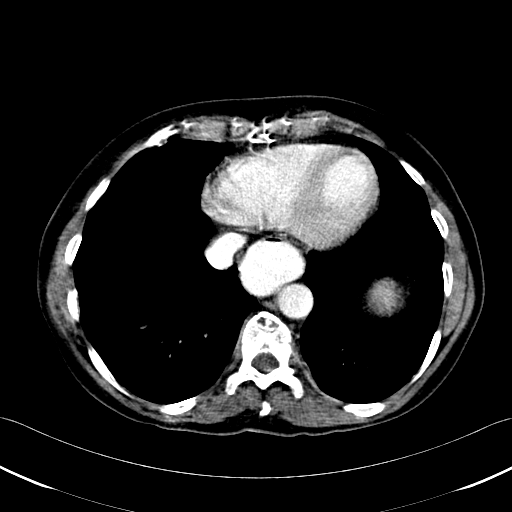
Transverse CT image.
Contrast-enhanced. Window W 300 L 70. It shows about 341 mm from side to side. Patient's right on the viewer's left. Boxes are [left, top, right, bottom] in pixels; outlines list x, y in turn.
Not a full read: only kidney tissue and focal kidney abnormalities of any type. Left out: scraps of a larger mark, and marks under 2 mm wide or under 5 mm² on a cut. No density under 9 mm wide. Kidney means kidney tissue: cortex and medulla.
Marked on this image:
No kidney is on this slice, which lies about 4 cm above the level of the kidneys.